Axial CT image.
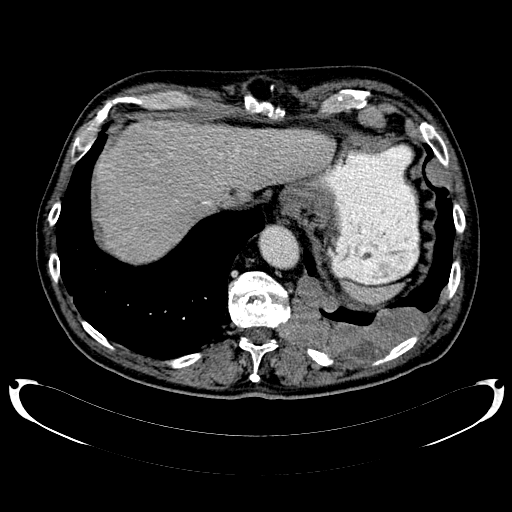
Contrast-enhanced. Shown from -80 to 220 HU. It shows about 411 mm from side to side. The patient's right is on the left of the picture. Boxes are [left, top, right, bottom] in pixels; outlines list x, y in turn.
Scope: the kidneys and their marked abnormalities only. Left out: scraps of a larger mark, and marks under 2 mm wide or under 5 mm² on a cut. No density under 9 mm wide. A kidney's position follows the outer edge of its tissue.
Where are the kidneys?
The slice lies above the level of the kidneys, by roughly 3 cm; no kidney tissue is cut.
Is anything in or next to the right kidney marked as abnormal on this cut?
No.
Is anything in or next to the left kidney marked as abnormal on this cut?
No.